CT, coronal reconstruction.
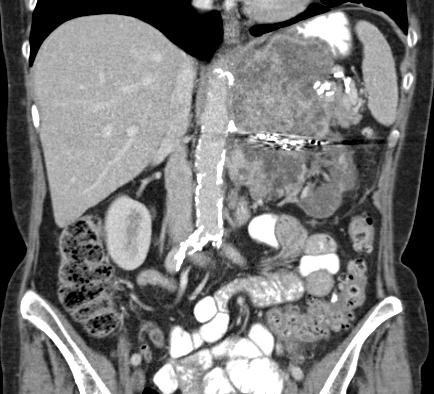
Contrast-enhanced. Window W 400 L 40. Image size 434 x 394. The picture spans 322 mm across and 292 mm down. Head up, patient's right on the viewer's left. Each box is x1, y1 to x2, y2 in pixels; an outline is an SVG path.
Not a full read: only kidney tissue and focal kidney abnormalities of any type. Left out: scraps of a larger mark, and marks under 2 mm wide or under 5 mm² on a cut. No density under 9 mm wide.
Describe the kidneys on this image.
Right kidney tissue: outline M122 195L137 200L144 205L151 214L152 220V238L148 254L143 264L133 270H125L117 265L113 261L107 248L105 231L107 211L114 200Z. The left kidney is not seen on this cut.
No focal abnormality is marked in the right kidney on this image.